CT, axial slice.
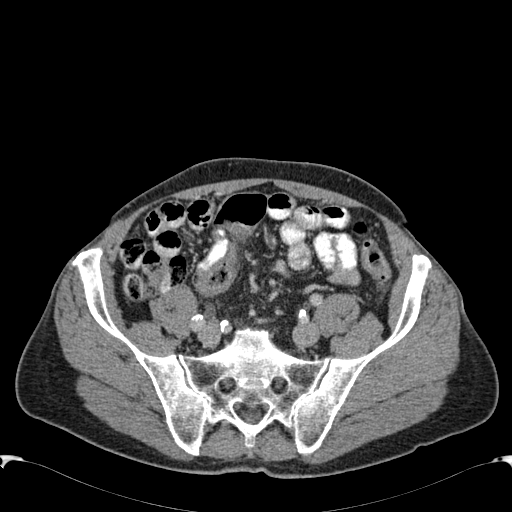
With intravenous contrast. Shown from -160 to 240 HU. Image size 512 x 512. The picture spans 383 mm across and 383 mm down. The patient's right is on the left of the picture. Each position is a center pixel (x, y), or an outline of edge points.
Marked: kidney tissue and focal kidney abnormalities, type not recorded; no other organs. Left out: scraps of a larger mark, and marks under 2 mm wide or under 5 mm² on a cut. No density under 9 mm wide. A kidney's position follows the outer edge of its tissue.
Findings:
This slice is roughly 8 cm below the level of the kidneys and shows no kidney.